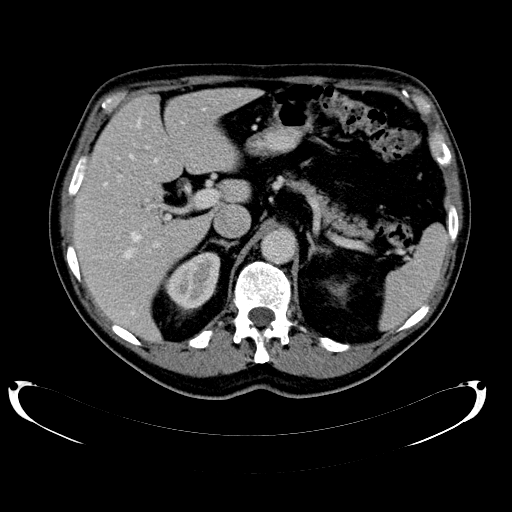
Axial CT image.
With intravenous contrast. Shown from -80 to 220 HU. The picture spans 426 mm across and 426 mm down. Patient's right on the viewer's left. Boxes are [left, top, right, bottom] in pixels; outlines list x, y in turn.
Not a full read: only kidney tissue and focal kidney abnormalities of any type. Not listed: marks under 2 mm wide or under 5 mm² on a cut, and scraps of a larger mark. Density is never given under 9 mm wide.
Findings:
Right kidney [164, 250, 222, 311]; the slice crosses its upper pole. The left kidney ends at about this level.
The right kidney shows no marked focal abnormality here.